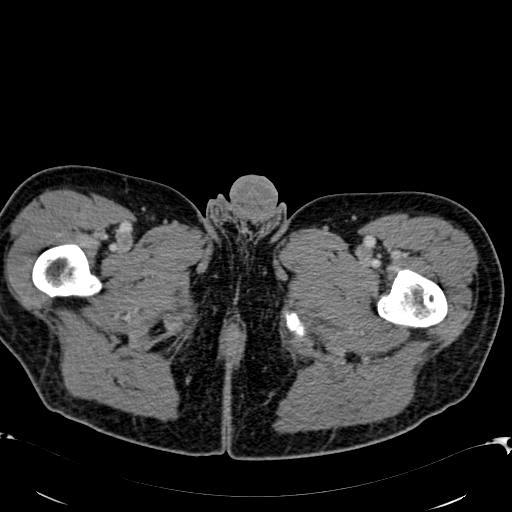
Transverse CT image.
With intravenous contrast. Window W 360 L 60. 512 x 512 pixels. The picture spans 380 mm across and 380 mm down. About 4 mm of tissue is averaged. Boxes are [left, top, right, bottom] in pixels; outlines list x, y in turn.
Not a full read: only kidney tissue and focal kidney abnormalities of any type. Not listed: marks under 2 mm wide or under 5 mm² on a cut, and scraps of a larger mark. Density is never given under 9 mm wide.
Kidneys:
This slice is roughly 18 cm below the level of the kidneys and shows no kidney.